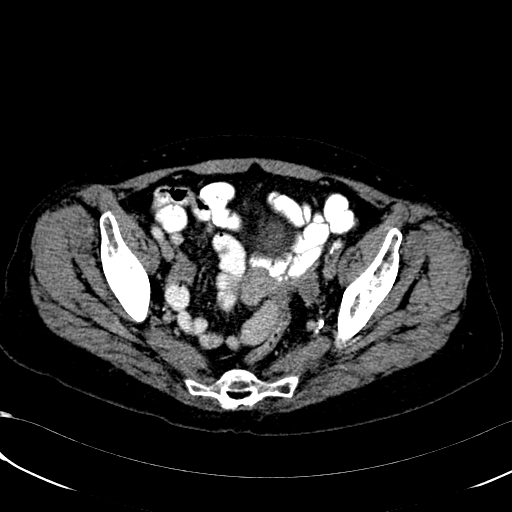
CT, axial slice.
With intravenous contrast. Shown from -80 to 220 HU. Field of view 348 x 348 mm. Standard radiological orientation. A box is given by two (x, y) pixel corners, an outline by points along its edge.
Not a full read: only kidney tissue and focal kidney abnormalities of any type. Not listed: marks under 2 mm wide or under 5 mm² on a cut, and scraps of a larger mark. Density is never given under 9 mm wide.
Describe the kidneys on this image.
No kidney is on this slice, which lies about 11 cm below the level of the kidneys.